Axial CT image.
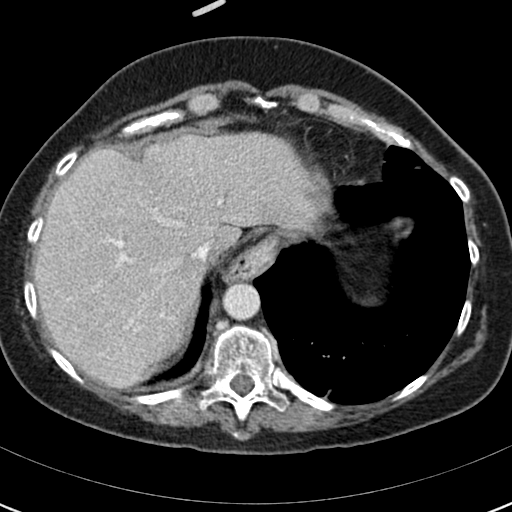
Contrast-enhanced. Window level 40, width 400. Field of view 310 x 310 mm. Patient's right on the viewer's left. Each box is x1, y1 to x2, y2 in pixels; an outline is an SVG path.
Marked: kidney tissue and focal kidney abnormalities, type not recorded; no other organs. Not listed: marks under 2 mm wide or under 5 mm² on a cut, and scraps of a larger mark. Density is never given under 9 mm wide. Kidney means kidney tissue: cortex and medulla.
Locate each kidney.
The slice lies above the level of the kidneys, by roughly 4 cm; no kidney tissue is cut.
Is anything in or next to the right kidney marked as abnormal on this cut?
No.
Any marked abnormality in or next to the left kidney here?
No.